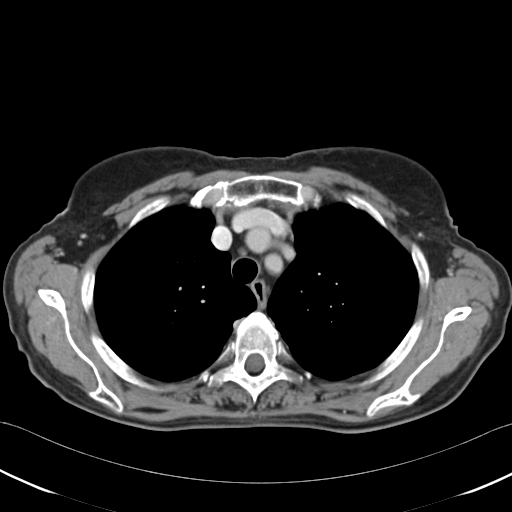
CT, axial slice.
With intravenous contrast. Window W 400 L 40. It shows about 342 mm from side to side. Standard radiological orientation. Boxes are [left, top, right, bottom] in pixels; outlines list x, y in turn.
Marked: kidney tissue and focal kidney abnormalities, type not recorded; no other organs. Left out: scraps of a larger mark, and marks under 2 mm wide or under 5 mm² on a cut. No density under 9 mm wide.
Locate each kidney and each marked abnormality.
This slice is roughly 21 cm above the level of the kidneys and shows no kidney.